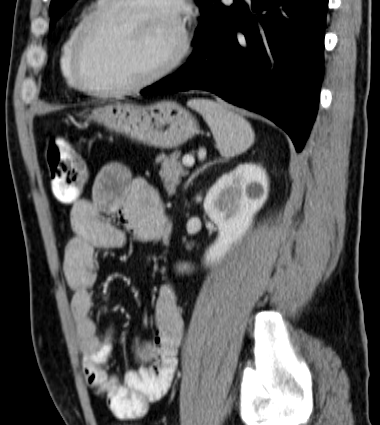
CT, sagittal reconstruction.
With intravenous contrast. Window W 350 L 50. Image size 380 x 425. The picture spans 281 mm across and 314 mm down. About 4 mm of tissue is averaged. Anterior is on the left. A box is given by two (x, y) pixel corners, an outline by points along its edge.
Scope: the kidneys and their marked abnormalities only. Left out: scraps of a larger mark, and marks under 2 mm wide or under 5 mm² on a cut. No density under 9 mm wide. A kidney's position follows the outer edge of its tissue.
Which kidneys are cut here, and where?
Left kidney tissue: outline (248, 166) (260, 167) (265, 174) (268, 184) (267, 199) (263, 207) (254, 217) (252, 225) (249, 227) (245, 234) (238, 239) (229, 250) (216, 262) (207, 265) (204, 262) (205, 254) (206, 251) (217, 240) (218, 231) (217, 226) (211, 221) (204, 211) (204, 200) (206, 194) (220, 177) (235, 167).
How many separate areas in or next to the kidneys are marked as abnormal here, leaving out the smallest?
One.
- 1.4 x 1.3 cm focal lesion of the left kidney, posterior upper pole, at (245, 182)-(264, 200); about 20 HU inside, close to water in density, lower than the kidney tissue beside it (about 135 HU).